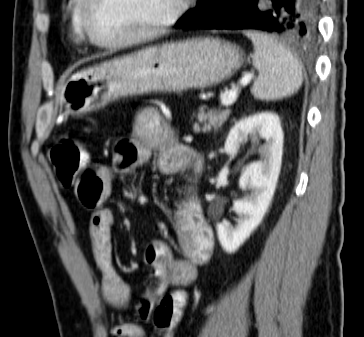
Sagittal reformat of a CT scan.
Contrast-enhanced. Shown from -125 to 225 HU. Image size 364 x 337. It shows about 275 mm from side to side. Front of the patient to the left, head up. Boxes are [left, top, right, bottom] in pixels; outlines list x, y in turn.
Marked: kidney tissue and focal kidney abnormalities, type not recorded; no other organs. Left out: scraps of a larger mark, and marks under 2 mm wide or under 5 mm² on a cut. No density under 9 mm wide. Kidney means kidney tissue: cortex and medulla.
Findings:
Left kidney tissue: outline [265, 111, 272, 111, 277, 113, 280, 116, 283, 123, 283, 153, 278, 181, 271, 203, 262, 221, 245, 242, 236, 251, 229, 253, 221, 245, 217, 233, 217, 226, 218, 224, 236, 224, 238, 217, 234, 212, 233, 206, 235, 201, 240, 199, 246, 193, 240, 186, 239, 181, 242, 174, 250, 164, 259, 158, 260, 153, 265, 145, 265, 142, 259, 137, 255, 139, 252, 137, 240, 148, 238, 153, 234, 157, 230, 157, 225, 152, 226, 137, 229, 134, 230, 129, 242, 118].